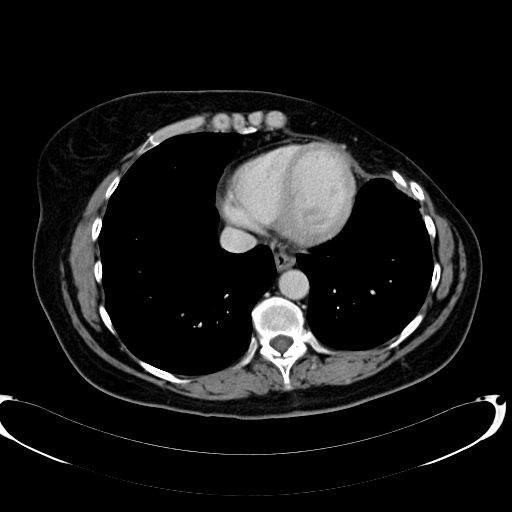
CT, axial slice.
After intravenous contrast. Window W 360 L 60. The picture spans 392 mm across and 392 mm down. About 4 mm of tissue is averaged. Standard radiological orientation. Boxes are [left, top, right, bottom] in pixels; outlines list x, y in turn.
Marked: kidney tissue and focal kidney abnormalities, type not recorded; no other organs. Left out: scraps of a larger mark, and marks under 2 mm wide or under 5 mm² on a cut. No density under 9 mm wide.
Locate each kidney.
No kidney is on this slice, which lies about 6 cm above the level of the kidneys.
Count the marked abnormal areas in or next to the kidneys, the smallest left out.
None.